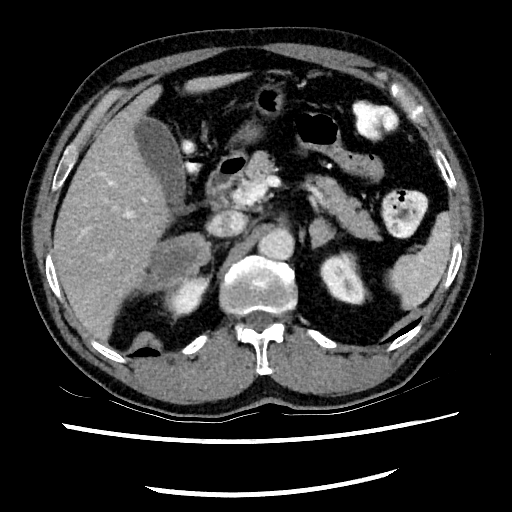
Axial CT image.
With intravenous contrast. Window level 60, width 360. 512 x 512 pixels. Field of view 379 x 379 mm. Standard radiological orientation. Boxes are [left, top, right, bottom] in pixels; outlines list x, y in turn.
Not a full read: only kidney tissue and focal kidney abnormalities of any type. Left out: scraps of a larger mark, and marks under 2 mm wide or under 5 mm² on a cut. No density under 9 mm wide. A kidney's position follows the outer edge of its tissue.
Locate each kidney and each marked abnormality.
Right kidney tissue: outline [193, 277, 206, 278, 208, 280, 208, 287, 203, 292, 197, 305, 190, 312, 178, 314, 174, 312, 169, 306, 168, 303, 169, 298, 172, 293, 175, 292, 181, 286, 183, 286, 190, 278]. Left kidney [320, 251, 368, 306]; the slice crosses its upper pole.
Mass next to the right kidney, 62 x 34 mm, outline [189, 234, 200, 235, 208, 242, 210, 246, 209, 262, 202, 265, 196, 274, 181, 280, 165, 290, 142, 293, 139, 290, 138, 277, 153, 249, 160, 243]; probably adrenal; average density 50 HU, hypodense to the adjacent parenchyma (125 HU).
No focal abnormality is marked in the left kidney on this image.